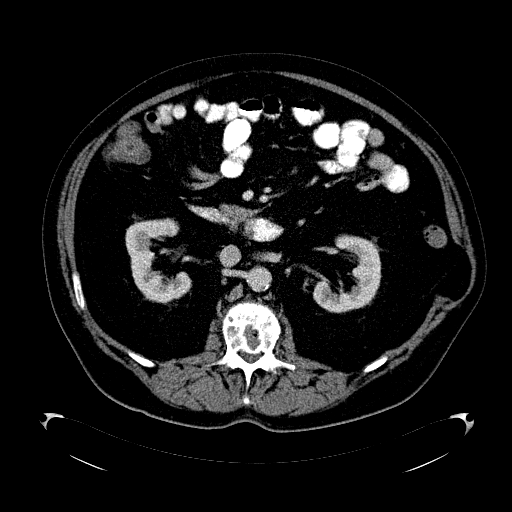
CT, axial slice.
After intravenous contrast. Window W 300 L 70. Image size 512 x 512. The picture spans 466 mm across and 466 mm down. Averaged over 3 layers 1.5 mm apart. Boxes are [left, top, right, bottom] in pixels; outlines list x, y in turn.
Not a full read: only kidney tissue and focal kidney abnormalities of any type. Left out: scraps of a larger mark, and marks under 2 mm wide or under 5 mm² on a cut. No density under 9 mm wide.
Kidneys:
Right kidney [123, 216, 193, 304]. Left kidney [312, 233, 382, 315].